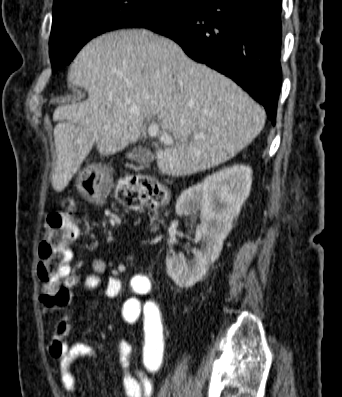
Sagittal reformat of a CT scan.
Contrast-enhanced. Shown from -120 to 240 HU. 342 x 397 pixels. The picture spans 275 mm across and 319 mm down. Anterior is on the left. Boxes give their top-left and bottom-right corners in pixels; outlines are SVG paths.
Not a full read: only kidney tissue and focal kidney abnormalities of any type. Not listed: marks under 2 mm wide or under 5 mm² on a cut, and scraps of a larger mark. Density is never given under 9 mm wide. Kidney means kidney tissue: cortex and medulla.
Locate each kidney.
The right renal parenchyma is at x1=165 y1=162 x2=254 y2=291.
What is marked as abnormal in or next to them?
7 by 6 mm abnormality of the right kidney, anterior lower third, at x1=165 y1=249 x2=174 y2=258.
The right kidney has an abnormality of 6 by 5 mm, posterior lower third, at x1=206 y1=262 x2=215 y2=269.